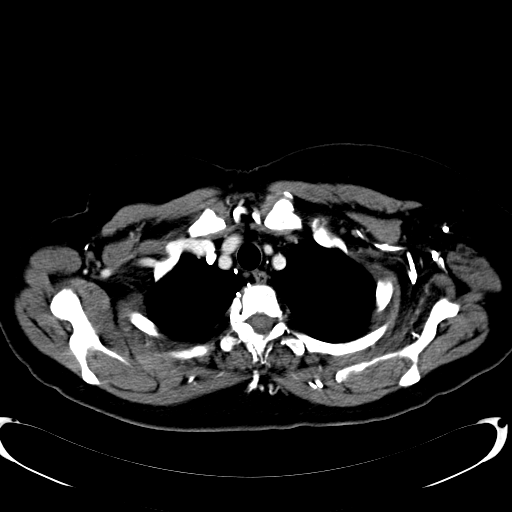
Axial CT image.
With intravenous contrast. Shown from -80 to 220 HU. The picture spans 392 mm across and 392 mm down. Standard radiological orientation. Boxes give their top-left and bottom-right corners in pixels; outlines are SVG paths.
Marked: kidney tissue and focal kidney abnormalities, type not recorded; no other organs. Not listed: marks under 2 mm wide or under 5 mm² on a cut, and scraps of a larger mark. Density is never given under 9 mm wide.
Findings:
This slice is about 26 cm above the level of the kidneys and shows no kidney.